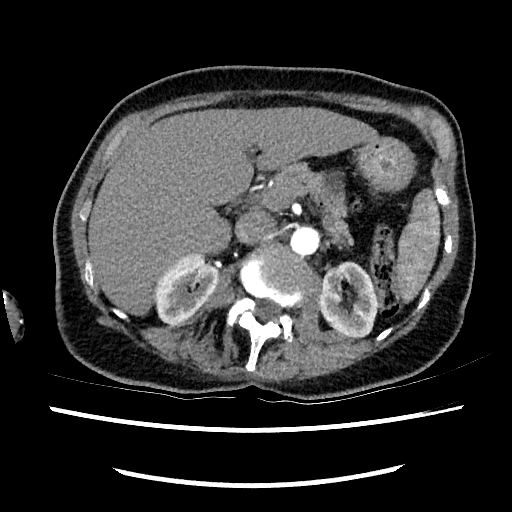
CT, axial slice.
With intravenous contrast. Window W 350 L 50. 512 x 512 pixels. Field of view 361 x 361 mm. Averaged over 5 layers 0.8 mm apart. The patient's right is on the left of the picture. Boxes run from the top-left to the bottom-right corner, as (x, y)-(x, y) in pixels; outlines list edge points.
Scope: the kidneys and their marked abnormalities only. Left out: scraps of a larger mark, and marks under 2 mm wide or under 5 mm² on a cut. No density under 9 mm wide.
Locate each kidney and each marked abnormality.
Right kidney tissue: outline (192, 255) (199, 255) (203, 259) (205, 257) (206, 265) (213, 267) (217, 270) (217, 285) (206, 302) (193, 315) (185, 319) (185, 321) (177, 325) (164, 323) (160, 316) (156, 303) (157, 284) (163, 276) (168, 271) (178, 265) (182, 259); the slice crosses its upper pole. Left kidney tissue: outline (342, 263) (358, 264) (357, 265) (368, 274) (372, 281) (373, 291) (376, 295) (377, 314) (374, 319) (374, 323) (371, 330) (368, 334) (364, 335) (364, 337) (352, 337) (350, 335) (340, 332) (327, 321) (320, 309) (325, 276) (333, 268) (336, 269) (341, 266).
No focal abnormality is marked in either kidney on this image.